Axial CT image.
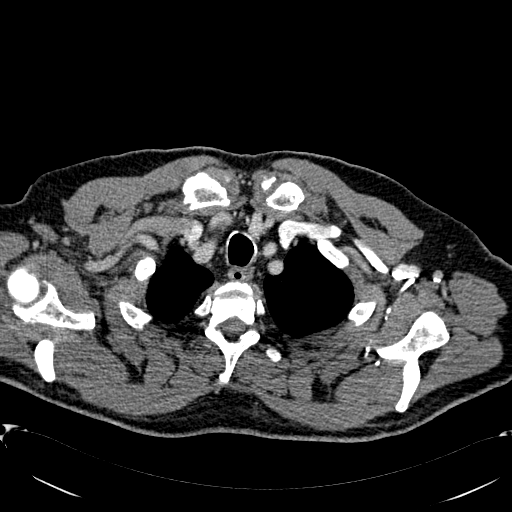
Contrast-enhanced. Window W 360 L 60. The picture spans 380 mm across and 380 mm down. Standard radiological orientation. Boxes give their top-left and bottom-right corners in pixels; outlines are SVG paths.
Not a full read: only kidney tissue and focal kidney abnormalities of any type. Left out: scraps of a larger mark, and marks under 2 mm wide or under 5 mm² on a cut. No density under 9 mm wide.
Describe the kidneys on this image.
The slice lies above the level of the kidney, by roughly 27 cm; no kidney tissue is cut.